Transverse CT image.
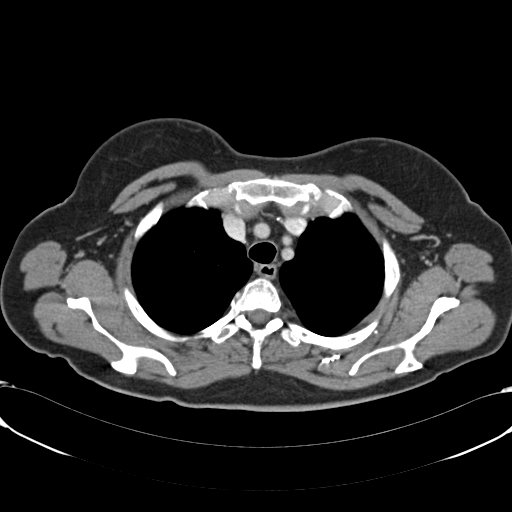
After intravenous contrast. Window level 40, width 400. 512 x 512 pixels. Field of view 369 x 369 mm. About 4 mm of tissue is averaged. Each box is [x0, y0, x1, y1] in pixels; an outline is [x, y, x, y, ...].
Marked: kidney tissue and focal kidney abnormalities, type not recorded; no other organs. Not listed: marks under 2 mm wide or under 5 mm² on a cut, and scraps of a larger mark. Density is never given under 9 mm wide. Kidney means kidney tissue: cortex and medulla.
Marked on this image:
The slice lies above the level of the kidneys, by about 21 cm; no kidney tissue is cut.